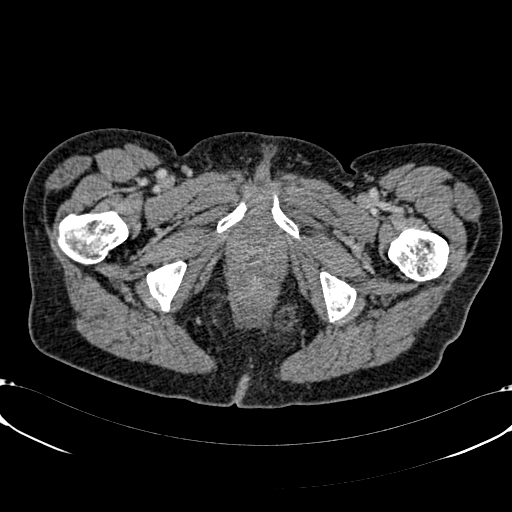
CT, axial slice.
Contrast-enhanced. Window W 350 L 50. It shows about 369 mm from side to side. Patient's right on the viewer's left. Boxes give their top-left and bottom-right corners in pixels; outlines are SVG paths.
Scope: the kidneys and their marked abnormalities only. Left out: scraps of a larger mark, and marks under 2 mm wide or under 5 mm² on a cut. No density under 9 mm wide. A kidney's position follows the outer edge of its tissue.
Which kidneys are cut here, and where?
This slice is about 20 cm below the level of the kidneys and shows no kidney.
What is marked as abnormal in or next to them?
None.